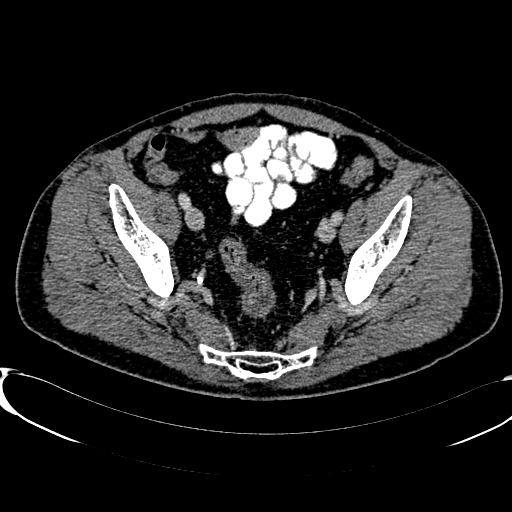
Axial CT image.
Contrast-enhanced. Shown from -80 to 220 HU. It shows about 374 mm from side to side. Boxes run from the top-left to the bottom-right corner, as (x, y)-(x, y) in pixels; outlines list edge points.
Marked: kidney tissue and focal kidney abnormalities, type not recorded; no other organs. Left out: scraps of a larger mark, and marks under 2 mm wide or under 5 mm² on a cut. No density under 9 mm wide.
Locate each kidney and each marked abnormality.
The slice lies below the level of the kidneys, by roughly 14 cm; no kidney tissue is cut.